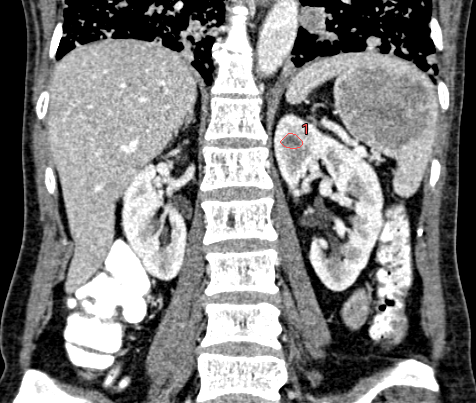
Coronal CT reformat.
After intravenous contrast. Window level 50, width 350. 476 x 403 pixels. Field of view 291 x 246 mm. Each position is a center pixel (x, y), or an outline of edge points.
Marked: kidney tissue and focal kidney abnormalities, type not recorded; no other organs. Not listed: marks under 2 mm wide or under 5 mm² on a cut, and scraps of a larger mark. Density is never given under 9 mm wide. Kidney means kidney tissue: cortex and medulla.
Right kidney tissue: outline (148, 167) (151, 168) (154, 175) (154, 181) (152, 184) (155, 191) (163, 196) (163, 202) (155, 215) (154, 221) (150, 225) (153, 233) (155, 235) (160, 232) (164, 236) (166, 236) (172, 231) (171, 211) (178, 211) (185, 221) (185, 255) (178, 274) (173, 279) (169, 280) (162, 280) (154, 276) (146, 266) (144, 262) (144, 256) (140, 254) (131, 245) (124, 228) (124, 206) (126, 202) (127, 188) (135, 177) (142, 170). Left kidney tissue: outline (286, 116) (296, 116) (303, 121) (312, 124) (325, 137) (334, 139) (350, 149) (353, 149) (376, 173) (381, 193) (383, 195) (383, 205) (381, 208) (381, 224) (379, 226) (376, 241) (371, 250) (370, 256) (365, 267) (358, 274) (355, 281) (346, 290) (333, 291) (325, 286) (314, 270) (309, 254) (311, 251) (312, 241) (315, 238) (321, 239) (325, 242) (325, 253) (329, 256) (333, 255) (337, 249) (342, 246) (347, 240) (347, 232) (352, 227) (350, 224) (350, 218) (353, 214) (353, 202) (356, 199) (353, 196) (338, 193) (337, 188) (327, 168) (324, 165) (324, 163) (320, 160) (319, 160) (299, 180) (300, 183) (296, 189) (299, 196) (297, 198) (293, 196) (288, 185) (281, 176) (280, 168) (275, 157) (274, 148) (274, 137) (276, 129) (281, 120).
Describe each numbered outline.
1. The left kidney has a focal abnormality of 12 x 7 mm, medial upper third.
Marked but not outlined on the picture:
Focal abnormality of the right kidney, at center (155, 226); seen only at its margin on this cut.